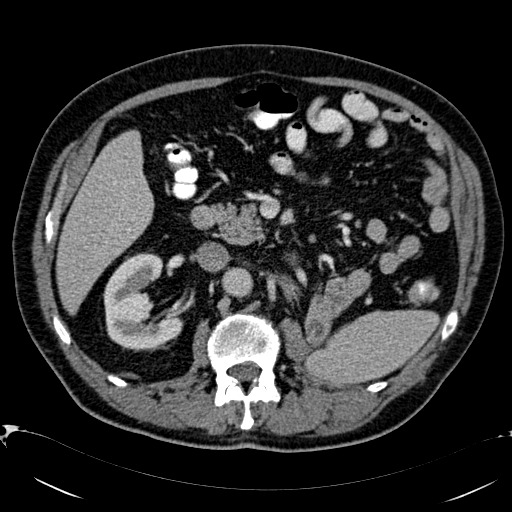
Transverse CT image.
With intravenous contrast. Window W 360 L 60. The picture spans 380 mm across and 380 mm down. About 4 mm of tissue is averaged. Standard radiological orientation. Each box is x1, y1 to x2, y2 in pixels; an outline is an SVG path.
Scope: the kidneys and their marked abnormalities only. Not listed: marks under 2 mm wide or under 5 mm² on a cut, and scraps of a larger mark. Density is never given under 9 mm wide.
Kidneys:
Right kidney tissue: outline M137 255H155L162 259V269L160 270V274L155 279L151 280L150 282L142 286L139 291L140 294L146 295V298L151 305L150 311L148 312L146 324L147 325L150 322L158 323L161 322L163 319L168 318H178L182 322L181 331L179 332L177 337L173 338L171 341H168L166 344L159 346L158 348H125L118 342L113 341L110 338L108 326L106 325V284L108 283L110 276L115 273L116 269L125 260Z; the slice crosses its middle third. The left kidney is absent.
No focal abnormality is recorded in the right kidney on this cut.